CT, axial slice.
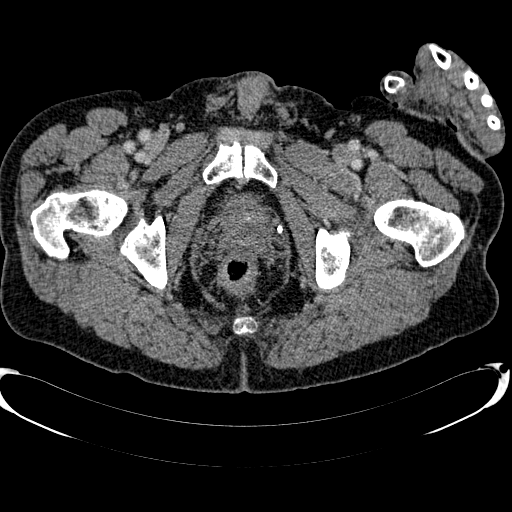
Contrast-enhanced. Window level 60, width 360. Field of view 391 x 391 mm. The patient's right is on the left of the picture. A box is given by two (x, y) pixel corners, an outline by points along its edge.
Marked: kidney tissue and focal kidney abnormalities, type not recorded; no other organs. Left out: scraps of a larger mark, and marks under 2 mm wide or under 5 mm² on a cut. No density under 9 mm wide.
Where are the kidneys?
No kidney is on this slice, which lies about 19 cm below the level of the kidneys.
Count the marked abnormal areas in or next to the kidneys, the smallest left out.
None.